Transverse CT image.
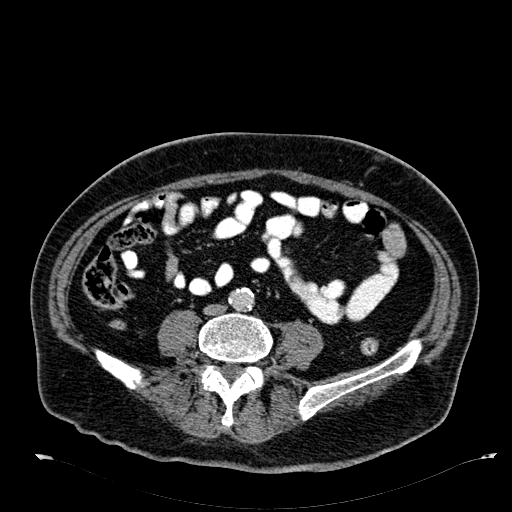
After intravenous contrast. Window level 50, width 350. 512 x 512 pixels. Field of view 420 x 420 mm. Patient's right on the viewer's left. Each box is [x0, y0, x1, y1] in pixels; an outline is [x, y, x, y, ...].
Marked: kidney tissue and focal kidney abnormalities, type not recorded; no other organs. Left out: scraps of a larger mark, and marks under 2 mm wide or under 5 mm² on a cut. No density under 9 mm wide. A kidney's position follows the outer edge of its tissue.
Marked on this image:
No kidney is on this slice, which lies roughly 5 cm below the level of the kidneys.